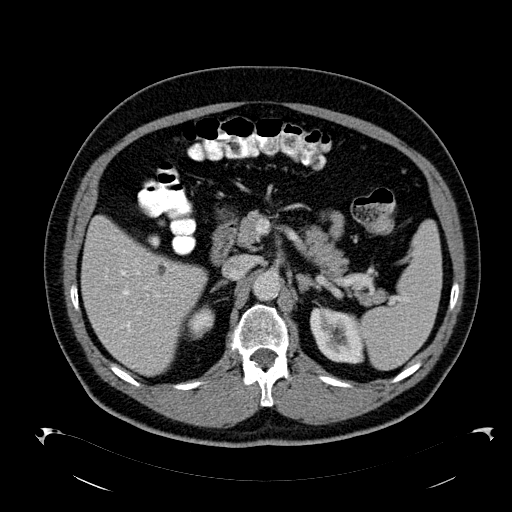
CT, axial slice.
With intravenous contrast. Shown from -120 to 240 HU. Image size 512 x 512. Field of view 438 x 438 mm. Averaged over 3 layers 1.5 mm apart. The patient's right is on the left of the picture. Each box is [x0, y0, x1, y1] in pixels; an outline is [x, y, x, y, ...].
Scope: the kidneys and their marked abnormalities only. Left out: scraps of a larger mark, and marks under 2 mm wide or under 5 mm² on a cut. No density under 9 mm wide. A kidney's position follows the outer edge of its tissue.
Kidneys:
Right kidney tissue: outline [204, 309, 208, 309, 212, 312, 213, 314, 213, 326, 209, 330, 204, 331, 199, 335, 195, 335, 191, 331, 190, 323, 194, 316]; the slice crosses its upper pole. Left kidney tissue: outline [314, 310, 332, 311, 335, 313, 352, 316, 356, 319, 356, 324, 363, 347, 363, 360, 361, 362, 357, 364, 336, 362, 322, 353, 318, 346, 318, 342, 315, 338, 314, 333, 311, 330, 310, 319, 311, 314]; the slice crosses its upper pole.
No focal abnormality is marked in either kidney on this image.